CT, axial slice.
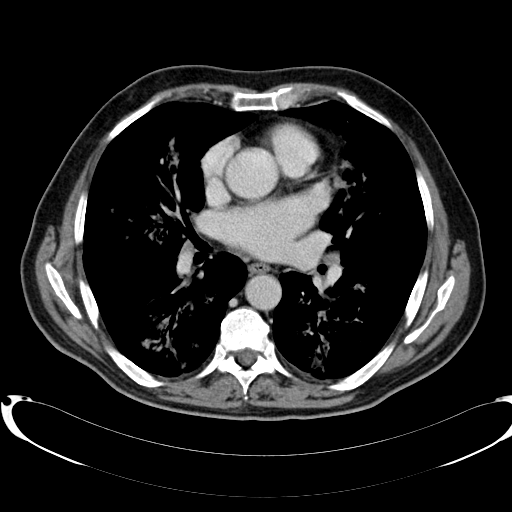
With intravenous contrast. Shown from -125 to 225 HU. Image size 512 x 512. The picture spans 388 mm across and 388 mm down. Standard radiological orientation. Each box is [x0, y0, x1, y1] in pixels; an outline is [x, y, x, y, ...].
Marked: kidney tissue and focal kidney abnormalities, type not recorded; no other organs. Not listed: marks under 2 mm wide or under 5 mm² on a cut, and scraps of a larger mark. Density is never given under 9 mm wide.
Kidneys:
The slice lies above the level of the kidneys, by roughly 15 cm; no kidney tissue is cut.